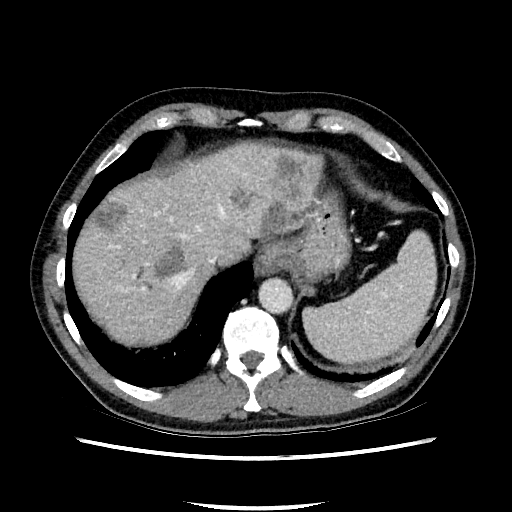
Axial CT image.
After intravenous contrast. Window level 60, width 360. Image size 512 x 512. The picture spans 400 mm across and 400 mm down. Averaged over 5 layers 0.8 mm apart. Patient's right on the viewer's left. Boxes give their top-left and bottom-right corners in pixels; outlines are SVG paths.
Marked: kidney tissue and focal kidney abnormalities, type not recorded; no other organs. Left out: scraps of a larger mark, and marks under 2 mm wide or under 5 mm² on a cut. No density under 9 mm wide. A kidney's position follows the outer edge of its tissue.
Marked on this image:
This slice is about 4 cm above the level of the kidneys and shows no kidney.